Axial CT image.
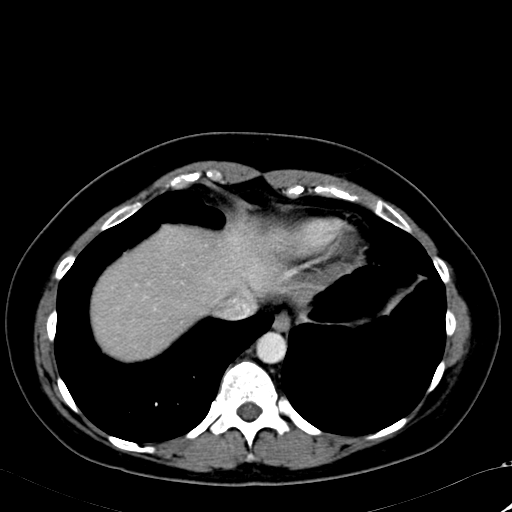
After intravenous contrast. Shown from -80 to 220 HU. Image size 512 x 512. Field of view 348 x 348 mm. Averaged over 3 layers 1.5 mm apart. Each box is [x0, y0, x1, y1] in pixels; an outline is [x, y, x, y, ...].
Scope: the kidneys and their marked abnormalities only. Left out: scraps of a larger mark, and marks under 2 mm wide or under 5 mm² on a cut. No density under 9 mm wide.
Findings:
The slice lies above the level of the kidneys, by roughly 3 cm; no kidney tissue is cut.